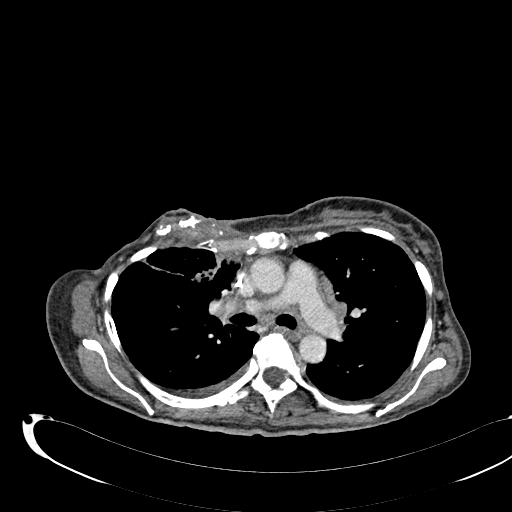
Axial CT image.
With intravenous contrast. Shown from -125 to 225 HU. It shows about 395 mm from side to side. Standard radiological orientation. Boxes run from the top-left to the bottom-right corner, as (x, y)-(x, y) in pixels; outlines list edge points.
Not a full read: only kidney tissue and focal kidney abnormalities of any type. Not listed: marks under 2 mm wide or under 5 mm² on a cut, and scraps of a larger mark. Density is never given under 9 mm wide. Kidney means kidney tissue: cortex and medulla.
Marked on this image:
The slice lies above the level of the kidneys, by roughly 13 cm; no kidney tissue is cut.